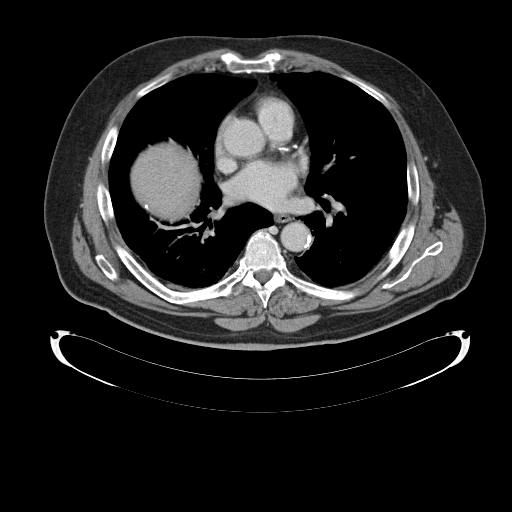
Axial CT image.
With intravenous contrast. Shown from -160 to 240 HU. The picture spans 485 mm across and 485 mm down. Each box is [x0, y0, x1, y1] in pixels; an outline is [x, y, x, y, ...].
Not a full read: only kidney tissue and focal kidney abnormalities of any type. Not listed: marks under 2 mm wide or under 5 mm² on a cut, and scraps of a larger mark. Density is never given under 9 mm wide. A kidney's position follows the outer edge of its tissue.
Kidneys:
No kidney is on this slice, which lies roughly 12 cm above the level of the kidneys.